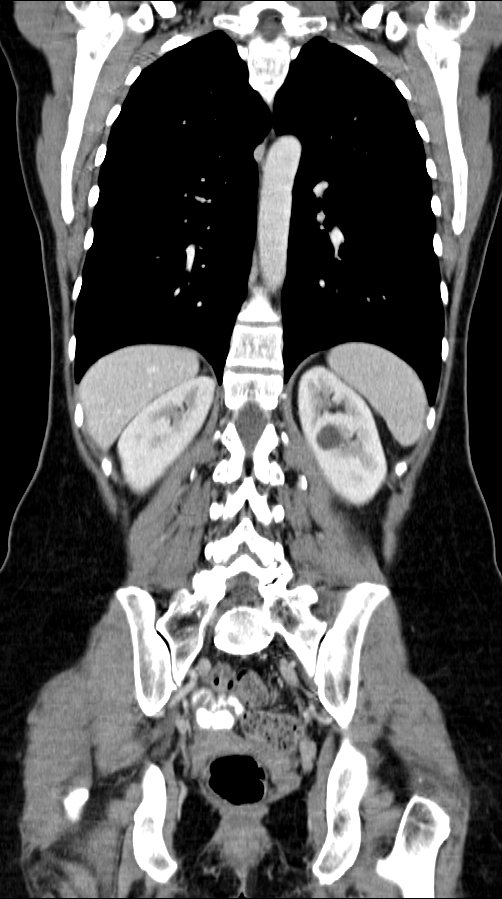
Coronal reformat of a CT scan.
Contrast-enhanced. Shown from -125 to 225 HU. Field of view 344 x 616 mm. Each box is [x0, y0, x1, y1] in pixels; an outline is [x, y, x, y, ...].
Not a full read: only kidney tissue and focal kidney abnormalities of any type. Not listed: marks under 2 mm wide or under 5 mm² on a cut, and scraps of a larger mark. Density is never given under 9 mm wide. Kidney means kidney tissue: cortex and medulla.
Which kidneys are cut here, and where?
Right kidney tissue: [116, 372, 217, 494]. The left renal parenchyma is at [296, 364, 389, 507].
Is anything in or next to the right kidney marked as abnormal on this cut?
No. No focal abnormality is marked in the right kidney on this image.
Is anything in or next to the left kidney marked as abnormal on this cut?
Yes. The left kidney has a lesion of 19 x 18 mm, medial part, at [315, 422, 343, 451]; average density 10 HU, hypodense to the adjacent parenchyma (150 HU).